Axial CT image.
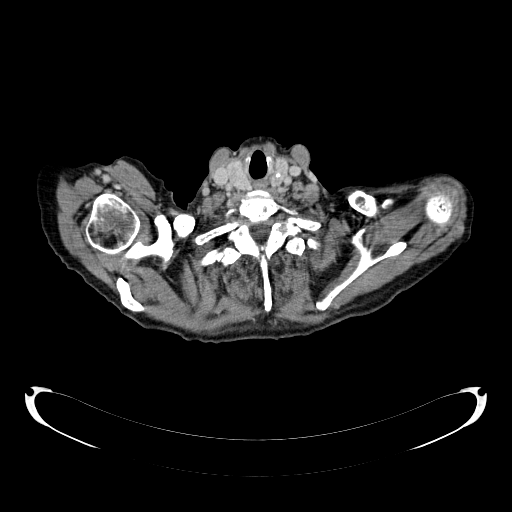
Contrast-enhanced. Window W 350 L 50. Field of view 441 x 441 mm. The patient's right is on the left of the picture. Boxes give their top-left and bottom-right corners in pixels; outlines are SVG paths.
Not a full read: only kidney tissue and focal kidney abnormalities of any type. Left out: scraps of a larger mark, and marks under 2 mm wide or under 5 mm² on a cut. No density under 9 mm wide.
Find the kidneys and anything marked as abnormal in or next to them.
The slice lies above the level of the kidneys, by about 23 cm; no kidney tissue is cut.